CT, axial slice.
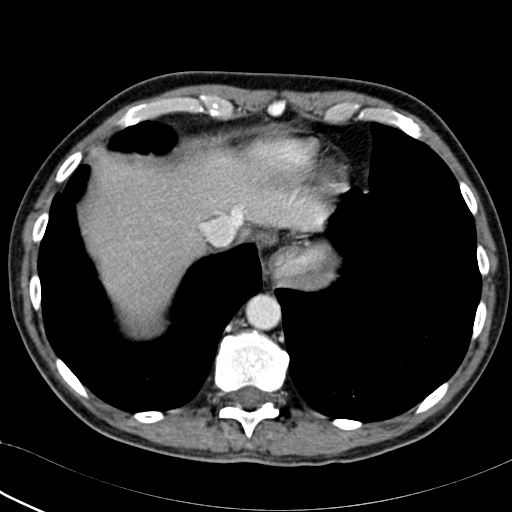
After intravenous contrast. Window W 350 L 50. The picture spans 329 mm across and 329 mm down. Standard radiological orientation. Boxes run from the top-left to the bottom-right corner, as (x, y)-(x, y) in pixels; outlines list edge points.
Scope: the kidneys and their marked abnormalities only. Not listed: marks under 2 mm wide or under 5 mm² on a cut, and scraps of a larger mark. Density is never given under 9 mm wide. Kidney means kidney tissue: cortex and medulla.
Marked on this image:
The slice lies above the level of the kidney, by about 4 cm; no kidney tissue is cut.